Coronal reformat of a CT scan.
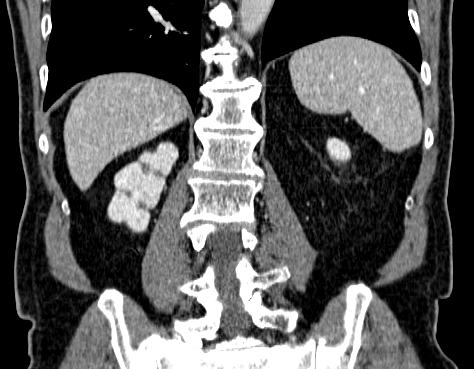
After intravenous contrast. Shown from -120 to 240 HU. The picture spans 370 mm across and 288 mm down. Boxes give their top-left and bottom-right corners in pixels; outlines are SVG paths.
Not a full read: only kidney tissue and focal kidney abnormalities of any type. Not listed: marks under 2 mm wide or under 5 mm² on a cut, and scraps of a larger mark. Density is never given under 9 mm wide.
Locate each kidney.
No right kidney on this image. Left kidney tissue: x1=324 y1=136 x2=353 y2=165.
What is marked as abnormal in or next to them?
No focal lesion is recorded in the left kidney on this cut.